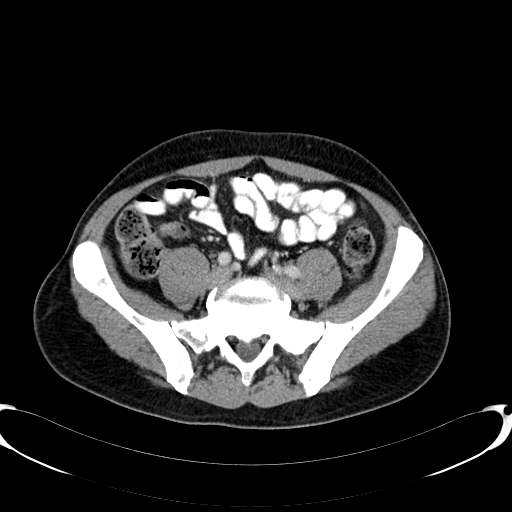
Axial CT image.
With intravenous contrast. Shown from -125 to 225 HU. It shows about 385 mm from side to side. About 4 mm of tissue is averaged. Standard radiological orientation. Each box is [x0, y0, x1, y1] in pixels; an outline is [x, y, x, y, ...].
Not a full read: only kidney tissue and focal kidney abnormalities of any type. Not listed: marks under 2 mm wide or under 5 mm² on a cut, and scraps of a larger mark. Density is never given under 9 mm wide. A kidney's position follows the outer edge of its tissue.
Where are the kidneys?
No kidney is on this slice, which lies about 6 cm below the level of the kidneys.
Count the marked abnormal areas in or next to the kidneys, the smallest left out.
None.